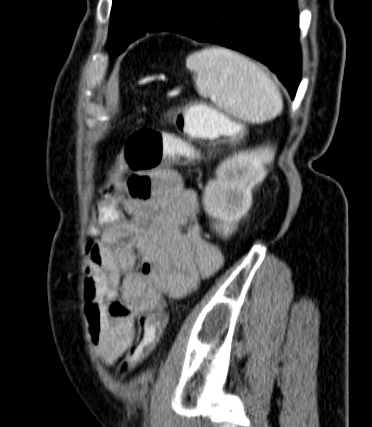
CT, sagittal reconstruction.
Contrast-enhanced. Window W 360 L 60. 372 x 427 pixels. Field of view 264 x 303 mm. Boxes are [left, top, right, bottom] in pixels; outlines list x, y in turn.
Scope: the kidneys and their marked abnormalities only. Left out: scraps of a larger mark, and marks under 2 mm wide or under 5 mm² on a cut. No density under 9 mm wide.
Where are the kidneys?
Left kidney tissue: [201, 146, 275, 240].
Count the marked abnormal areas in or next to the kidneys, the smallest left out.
None.
No focal lesion is recorded in the left kidney on this cut.